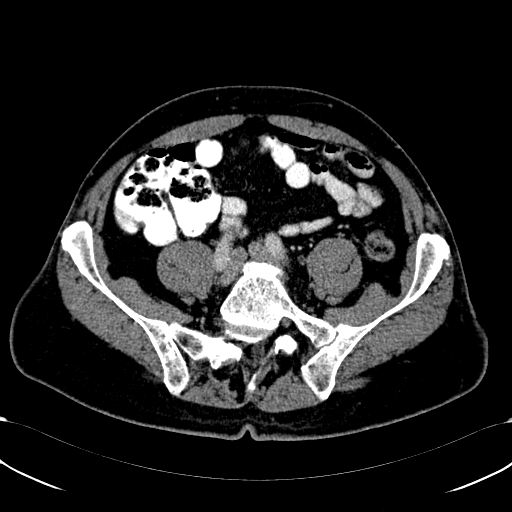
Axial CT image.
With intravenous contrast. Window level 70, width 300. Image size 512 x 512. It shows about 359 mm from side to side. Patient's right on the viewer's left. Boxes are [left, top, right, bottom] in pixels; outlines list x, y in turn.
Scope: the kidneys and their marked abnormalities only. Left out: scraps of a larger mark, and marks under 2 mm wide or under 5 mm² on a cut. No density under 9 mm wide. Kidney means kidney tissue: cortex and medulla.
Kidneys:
No kidney is on this slice, which lies about 5 cm below the level of the kidneys.